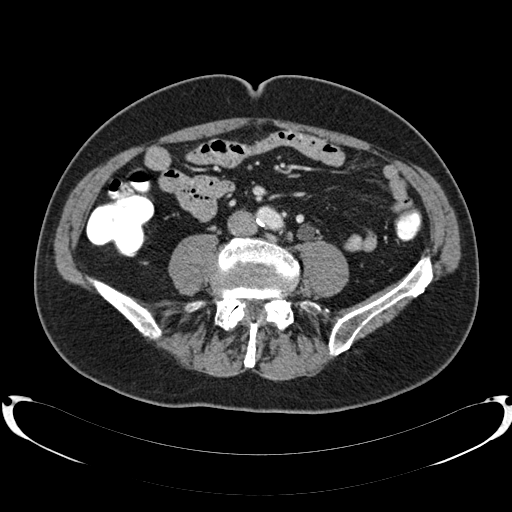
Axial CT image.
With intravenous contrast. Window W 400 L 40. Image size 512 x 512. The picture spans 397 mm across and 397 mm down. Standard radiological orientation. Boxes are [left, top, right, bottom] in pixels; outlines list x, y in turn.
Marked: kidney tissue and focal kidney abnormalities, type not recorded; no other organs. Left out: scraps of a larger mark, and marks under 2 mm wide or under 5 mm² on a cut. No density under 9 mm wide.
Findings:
The slice lies below the level of the kidneys, by less than 3 cm; no kidney tissue is cut.